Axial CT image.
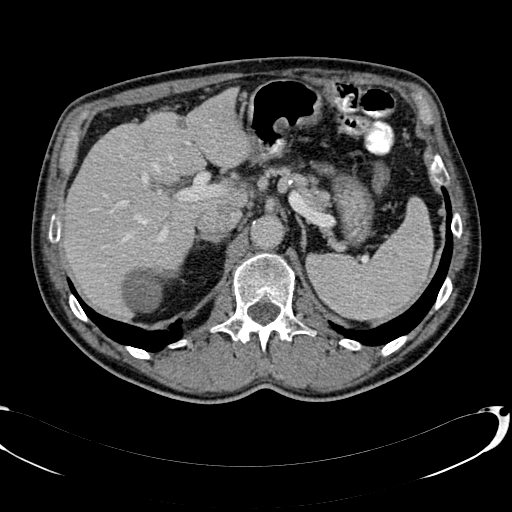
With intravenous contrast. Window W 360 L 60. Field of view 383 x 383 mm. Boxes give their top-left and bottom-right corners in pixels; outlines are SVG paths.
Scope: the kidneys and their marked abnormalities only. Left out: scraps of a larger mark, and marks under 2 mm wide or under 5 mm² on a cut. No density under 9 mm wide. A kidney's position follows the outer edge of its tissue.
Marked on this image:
No right kidney tissue is outlined on this cut, only the abnormality. The left kidney is not seen on this cut.
- 3.6 x 3.2 cm abnormality of the right kidney, at x1=120 y1=267 x2=164 y2=313; average density 40 HU.